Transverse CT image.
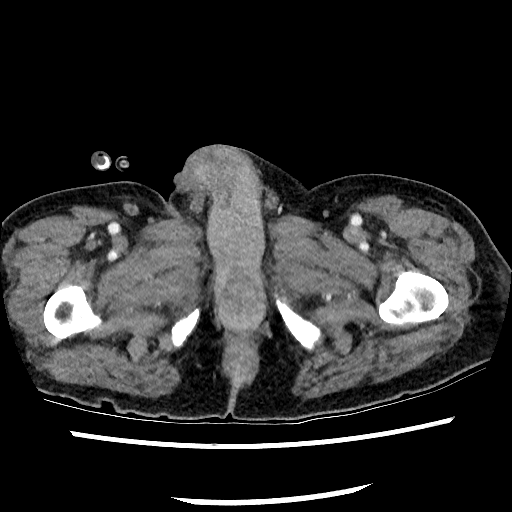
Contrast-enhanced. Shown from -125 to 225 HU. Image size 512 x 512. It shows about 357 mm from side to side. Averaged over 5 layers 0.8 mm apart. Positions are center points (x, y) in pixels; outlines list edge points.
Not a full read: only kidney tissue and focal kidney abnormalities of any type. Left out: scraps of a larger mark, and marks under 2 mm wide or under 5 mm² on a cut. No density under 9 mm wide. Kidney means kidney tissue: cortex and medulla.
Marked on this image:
The slice lies below the level of the kidneys, by roughly 18 cm; no kidney tissue is cut.